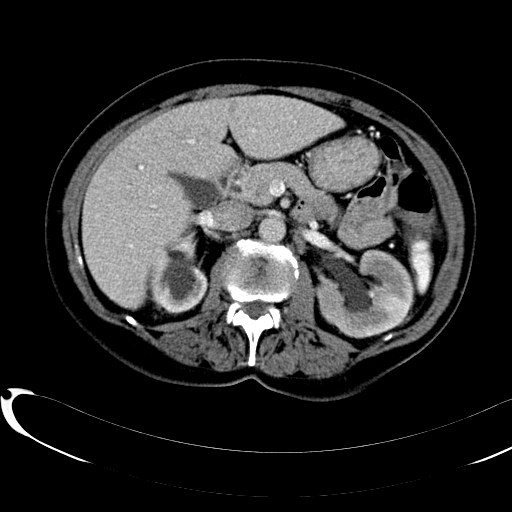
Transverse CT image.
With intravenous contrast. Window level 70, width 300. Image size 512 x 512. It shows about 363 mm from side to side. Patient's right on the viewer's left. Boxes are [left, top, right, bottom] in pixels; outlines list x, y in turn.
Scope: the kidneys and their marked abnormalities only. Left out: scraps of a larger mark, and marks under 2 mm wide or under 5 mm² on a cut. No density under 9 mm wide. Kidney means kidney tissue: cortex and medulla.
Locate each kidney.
Right kidney [150, 252, 210, 315]. The left renal parenchyma is at [314, 248, 415, 339], cut through its mid portion.
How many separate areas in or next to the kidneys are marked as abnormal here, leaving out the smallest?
None.
No abnormality is recorded in either kidney on this cut.